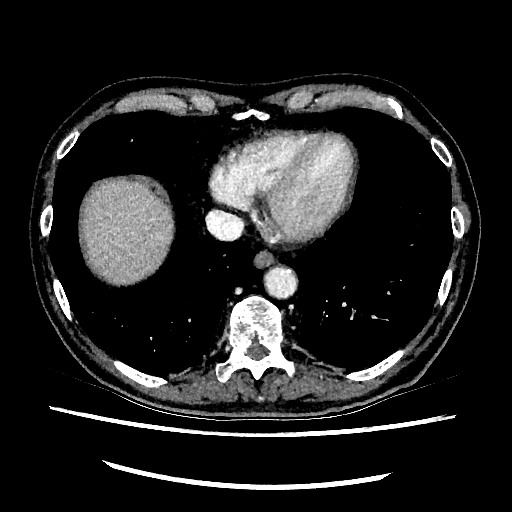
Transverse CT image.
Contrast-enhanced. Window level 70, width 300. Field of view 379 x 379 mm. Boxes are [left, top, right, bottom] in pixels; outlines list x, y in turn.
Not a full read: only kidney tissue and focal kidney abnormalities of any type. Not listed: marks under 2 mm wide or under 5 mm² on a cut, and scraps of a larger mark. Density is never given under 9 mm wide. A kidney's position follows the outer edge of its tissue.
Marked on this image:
This slice is roughly 7 cm above the level of the kidneys and shows no kidney.